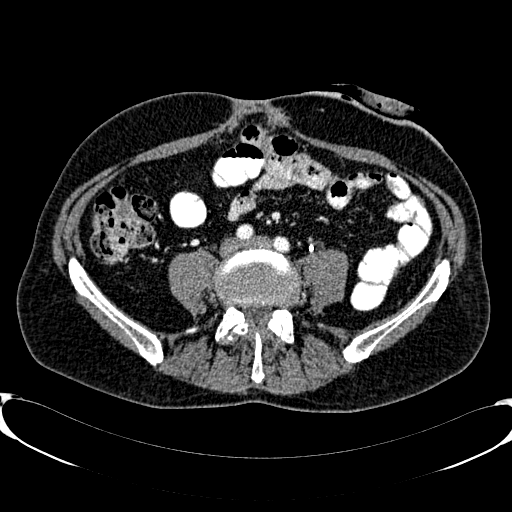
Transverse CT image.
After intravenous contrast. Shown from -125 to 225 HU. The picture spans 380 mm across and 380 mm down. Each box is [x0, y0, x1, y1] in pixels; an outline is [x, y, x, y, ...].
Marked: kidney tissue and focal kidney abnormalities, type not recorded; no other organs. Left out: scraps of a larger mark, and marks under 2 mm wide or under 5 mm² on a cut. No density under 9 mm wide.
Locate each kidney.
This slice is roughly 5 cm below the level of the kidneys and shows no kidney.
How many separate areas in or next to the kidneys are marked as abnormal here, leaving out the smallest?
None.